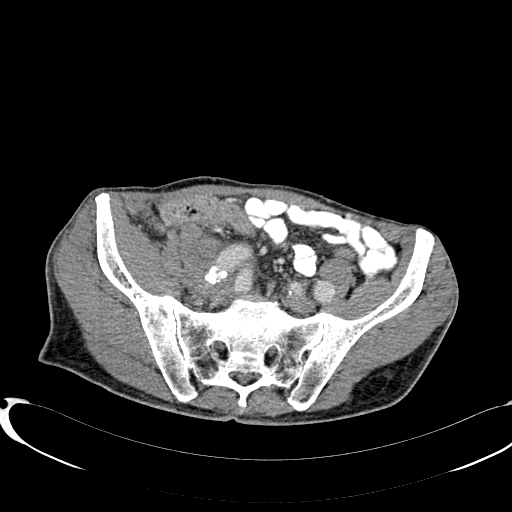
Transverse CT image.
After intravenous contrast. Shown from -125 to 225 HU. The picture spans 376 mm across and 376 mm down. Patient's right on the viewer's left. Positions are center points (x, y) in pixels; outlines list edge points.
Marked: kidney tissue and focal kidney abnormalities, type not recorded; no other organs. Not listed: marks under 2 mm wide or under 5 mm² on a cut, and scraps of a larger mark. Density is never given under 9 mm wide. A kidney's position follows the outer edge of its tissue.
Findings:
This slice is about 10 cm below the level of the kidneys and shows no kidney.